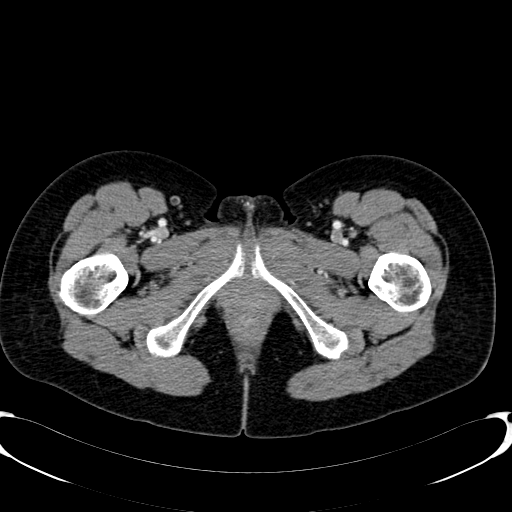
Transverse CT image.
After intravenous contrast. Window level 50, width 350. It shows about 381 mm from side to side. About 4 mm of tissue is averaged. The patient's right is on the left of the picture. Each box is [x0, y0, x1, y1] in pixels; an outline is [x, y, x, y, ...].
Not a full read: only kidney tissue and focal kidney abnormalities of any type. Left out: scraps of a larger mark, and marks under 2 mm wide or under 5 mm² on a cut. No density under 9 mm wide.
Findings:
No kidney is on this slice, which lies about 23 cm below the level of the kidneys.